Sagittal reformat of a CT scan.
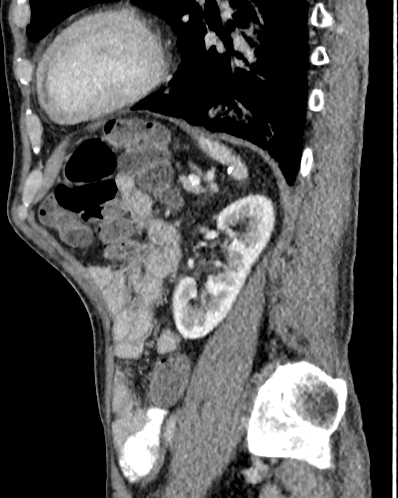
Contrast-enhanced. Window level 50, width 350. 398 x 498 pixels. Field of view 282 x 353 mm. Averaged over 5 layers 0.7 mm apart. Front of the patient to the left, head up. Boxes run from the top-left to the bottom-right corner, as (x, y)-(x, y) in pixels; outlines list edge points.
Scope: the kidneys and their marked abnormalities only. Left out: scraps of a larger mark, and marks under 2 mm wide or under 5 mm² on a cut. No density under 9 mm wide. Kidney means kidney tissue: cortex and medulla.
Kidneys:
Left kidney (171, 192)-(276, 341).
The left kidney shows no marked lesion here.